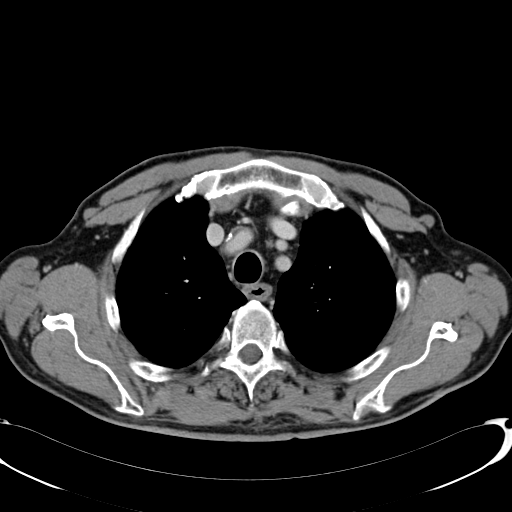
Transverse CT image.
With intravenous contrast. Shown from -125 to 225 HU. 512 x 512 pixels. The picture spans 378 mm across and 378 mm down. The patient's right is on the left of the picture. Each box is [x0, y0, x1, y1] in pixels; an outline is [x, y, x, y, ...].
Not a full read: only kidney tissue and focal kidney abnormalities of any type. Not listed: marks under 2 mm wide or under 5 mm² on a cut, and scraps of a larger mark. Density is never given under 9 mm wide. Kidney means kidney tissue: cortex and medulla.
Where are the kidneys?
The slice lies above the level of the kidneys, by roughly 26 cm; no kidney tissue is cut.
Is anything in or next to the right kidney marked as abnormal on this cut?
No.
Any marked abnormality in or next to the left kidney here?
No.